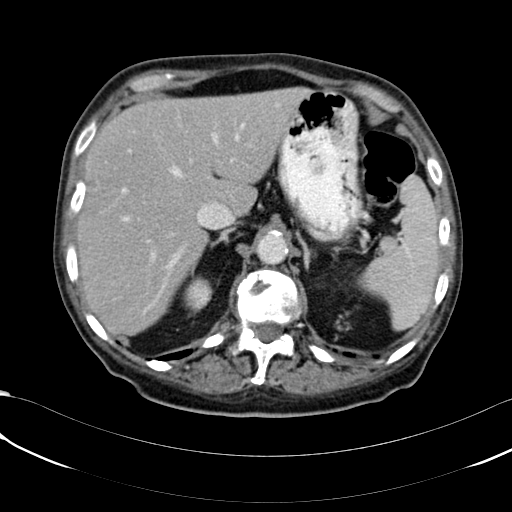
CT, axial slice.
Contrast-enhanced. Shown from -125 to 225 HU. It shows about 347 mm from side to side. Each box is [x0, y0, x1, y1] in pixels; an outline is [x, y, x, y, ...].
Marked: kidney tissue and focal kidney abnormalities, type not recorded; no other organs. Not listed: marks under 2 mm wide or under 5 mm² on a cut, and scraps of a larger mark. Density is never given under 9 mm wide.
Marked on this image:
Right kidney [182, 278, 213, 310], cut through its upper pole. The left kidney is not seen on this cut.
The right kidney shows no marked lesion here.